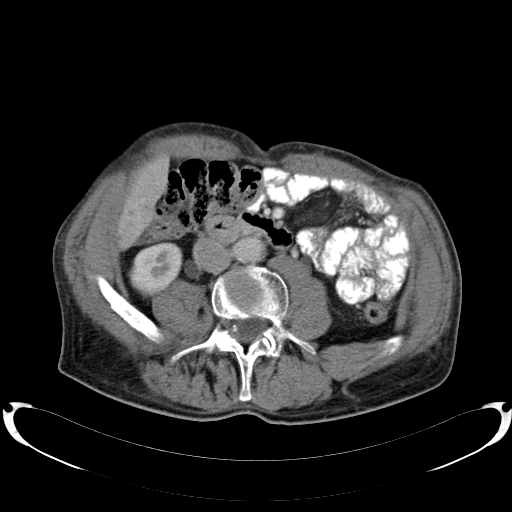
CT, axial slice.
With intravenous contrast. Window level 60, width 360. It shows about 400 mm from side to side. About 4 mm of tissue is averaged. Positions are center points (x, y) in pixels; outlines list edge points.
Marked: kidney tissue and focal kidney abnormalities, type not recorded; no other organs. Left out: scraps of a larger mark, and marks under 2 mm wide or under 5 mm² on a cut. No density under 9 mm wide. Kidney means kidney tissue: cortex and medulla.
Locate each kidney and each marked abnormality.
Right kidney tissue: outline (160, 243) (175, 244) (179, 248) (180, 254) (182, 255) (182, 264) (180, 265) (177, 276) (175, 277) (173, 282) (169, 284) (168, 287) (161, 289) (159, 292) (145, 294) (134, 287) (132, 283) (131, 275) (134, 260) (136, 259) (138, 253) (141, 251) (145, 250) (148, 247) (154, 246) (155, 244); the slice crosses its lower third. The left kidney ends at about this level.
No focal abnormality is recorded in the right kidney on this cut.